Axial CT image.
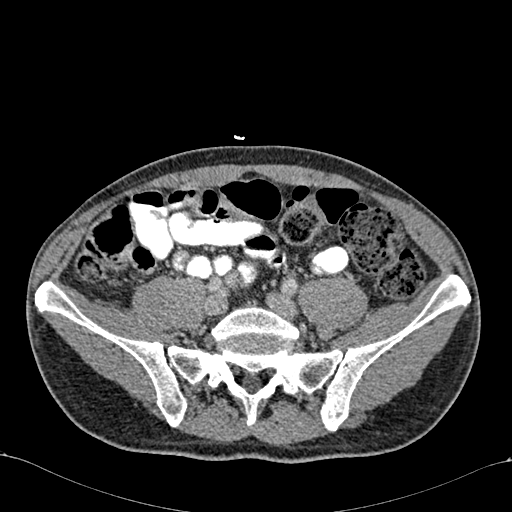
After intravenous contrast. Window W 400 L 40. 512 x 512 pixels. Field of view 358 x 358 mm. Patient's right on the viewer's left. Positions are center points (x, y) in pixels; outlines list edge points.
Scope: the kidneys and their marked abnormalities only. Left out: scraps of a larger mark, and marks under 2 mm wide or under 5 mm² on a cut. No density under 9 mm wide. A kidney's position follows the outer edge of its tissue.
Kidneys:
No kidney is on this slice, which lies about 5 cm below the level of the kidney.